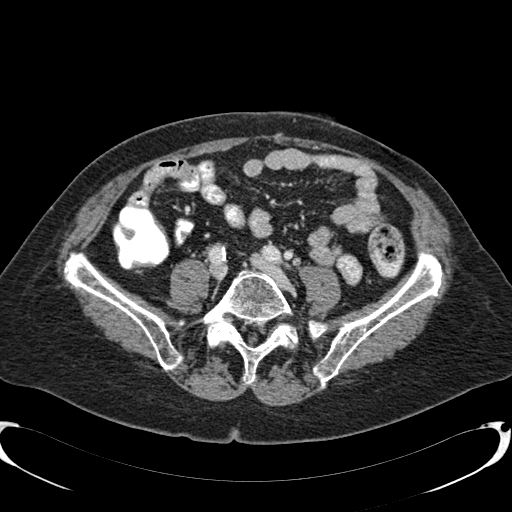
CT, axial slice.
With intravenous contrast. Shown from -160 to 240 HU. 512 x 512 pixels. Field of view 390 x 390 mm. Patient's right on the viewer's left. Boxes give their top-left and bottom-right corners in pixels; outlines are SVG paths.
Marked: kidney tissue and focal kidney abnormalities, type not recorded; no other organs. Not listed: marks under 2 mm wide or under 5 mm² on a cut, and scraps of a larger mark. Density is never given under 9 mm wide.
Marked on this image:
No kidney is on this slice, which lies roughly 4 cm below the level of the kidney.